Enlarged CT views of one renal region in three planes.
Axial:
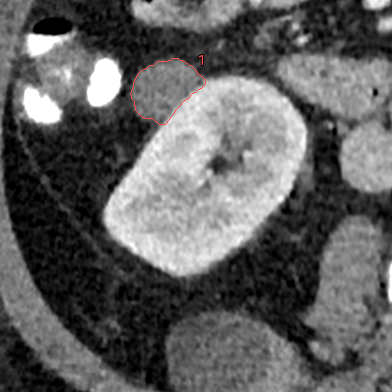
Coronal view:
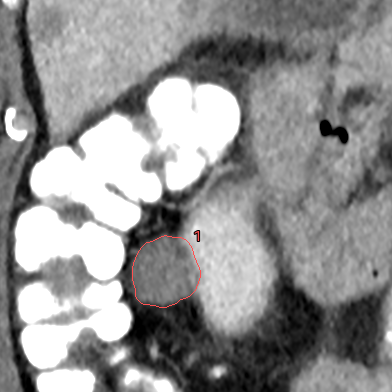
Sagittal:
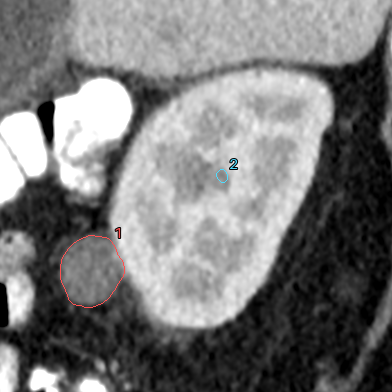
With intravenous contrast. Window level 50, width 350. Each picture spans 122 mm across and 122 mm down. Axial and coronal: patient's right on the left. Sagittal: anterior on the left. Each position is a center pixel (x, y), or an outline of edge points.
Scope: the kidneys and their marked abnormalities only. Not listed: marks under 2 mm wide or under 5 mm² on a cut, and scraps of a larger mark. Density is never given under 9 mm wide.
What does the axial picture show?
Right kidney tissue: outline (227, 76) (236, 76) (239, 80) (254, 81) (262, 87) (269, 87) (291, 105) (303, 121) (308, 133) (306, 156) (299, 168) (299, 176) (292, 186) (290, 193) (286, 196) (274, 215) (262, 227) (256, 238) (247, 245) (239, 248) (229, 258) (221, 261) (202, 274) (188, 276) (167, 274) (163, 269) (158, 268) (153, 263) (143, 260) (139, 255) (122, 245) (112, 235) (106, 222) (106, 211) (112, 196) (125, 181) (126, 176) (140, 158) (150, 139) (160, 128) (160, 124) (166, 122) (173, 111) (191, 92) (201, 87) (207, 81) (219, 81); the slice crosses its lower pole.
1. The right kidney has a focal abnormality of 23 mm, anterolateral part, about 45 HU inside, lower than the kidney tissue beside it (about 165 HU).
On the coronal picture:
Right kidney tissue: outline (227, 200) (247, 201) (248, 221) (258, 238) (270, 273) (267, 294) (260, 313) (250, 324) (235, 334) (225, 333) (210, 320) (207, 308) (196, 289) (198, 273) (190, 249) (181, 239) (189, 229) (191, 222) (198, 212) (215, 205) (221, 205).
1. The right kidney has a focal abnormality of 23 mm, lateral part.
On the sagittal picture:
Right kidney tissue: outline (238, 72) (291, 72) (315, 78) (322, 82) (330, 93) (331, 118) (320, 145) (311, 187) (282, 238) (269, 273) (242, 309) (230, 320) (210, 327) (191, 329) (167, 327) (156, 321) (145, 308) (140, 294) (124, 272) (122, 264) (115, 254) (109, 237) (111, 235) (111, 212) (115, 195) (126, 159) (145, 123) (160, 109) (189, 89) (203, 82).
1. Focal abnormality of the right kidney, anterior lower pole, 22 mm.
2. Focal abnormality of the right kidney, under 5 mm on this cut.
Axial center (168, 91), coronal center (166, 271) and sagittal center (92, 271) show the same focal abnormality: right kidney, anterolateral lower pole, 22 x 20 x 21 mm (transverse x AP x craniocaudal).